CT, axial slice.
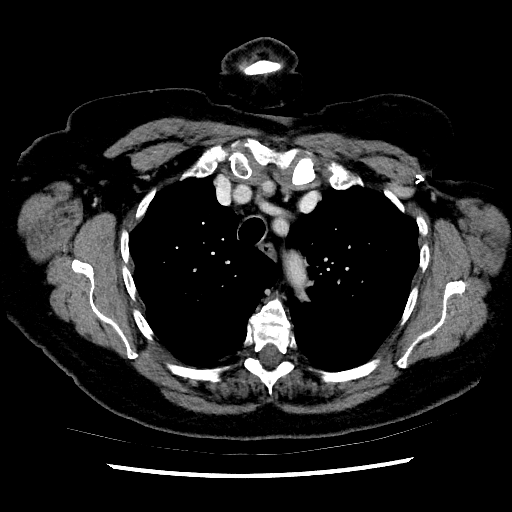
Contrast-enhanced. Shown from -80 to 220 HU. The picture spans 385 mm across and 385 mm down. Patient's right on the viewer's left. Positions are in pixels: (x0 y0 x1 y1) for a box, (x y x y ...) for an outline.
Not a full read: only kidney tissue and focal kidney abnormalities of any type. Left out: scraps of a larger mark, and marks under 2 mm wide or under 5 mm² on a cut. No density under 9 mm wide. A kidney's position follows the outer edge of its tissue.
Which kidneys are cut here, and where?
This slice is roughly 15 cm above the level of the kidneys and shows no kidney.
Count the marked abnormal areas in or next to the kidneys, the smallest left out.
None.